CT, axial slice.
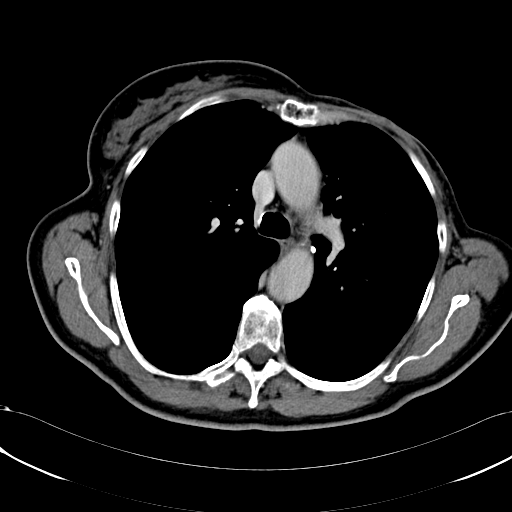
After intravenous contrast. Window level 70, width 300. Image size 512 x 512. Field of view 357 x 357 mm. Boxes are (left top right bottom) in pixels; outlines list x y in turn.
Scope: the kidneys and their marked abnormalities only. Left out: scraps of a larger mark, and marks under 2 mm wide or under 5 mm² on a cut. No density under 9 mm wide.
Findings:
The slice lies above the level of the kidneys, by about 20 cm; no kidney tissue is cut.